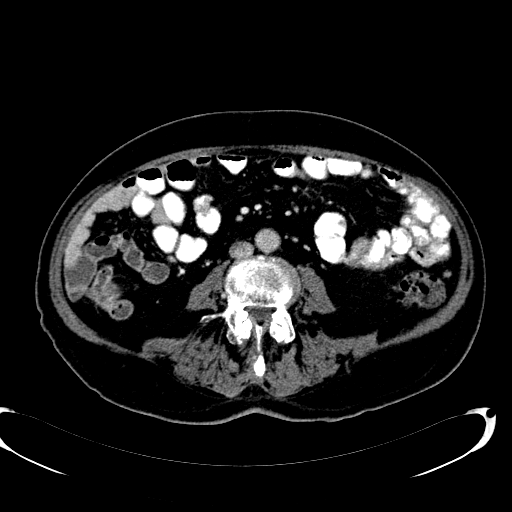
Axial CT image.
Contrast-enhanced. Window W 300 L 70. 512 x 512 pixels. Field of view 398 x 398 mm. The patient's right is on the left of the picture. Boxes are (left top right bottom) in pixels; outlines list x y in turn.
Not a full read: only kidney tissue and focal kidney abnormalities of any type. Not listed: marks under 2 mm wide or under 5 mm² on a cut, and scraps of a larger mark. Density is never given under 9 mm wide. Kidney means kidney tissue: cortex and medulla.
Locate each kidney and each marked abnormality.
No kidney is on this slice, which lies less than 3 cm below the level of the kidneys.